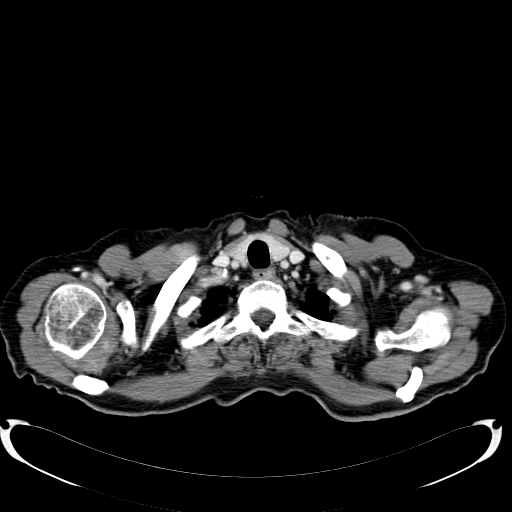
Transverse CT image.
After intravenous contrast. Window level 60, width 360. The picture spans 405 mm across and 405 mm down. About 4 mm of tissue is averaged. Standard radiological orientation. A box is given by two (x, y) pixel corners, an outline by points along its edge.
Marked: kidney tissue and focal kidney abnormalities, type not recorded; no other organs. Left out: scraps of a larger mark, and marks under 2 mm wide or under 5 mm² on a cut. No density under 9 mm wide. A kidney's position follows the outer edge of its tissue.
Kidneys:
No kidney is on this slice, which lies roughly 29 cm above the level of the kidney.